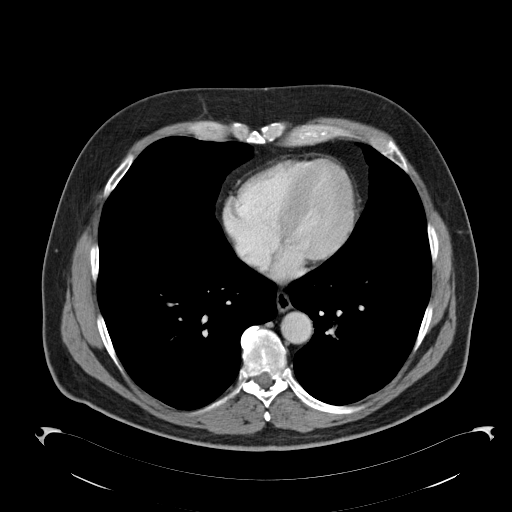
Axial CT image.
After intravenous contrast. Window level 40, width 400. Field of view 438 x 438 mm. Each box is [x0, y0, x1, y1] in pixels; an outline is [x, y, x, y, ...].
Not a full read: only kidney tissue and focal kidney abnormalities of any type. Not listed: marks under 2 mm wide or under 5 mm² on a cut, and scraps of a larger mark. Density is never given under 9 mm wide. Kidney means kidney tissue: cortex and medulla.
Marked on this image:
No kidney is on this slice, which lies about 10 cm above the level of the kidneys.